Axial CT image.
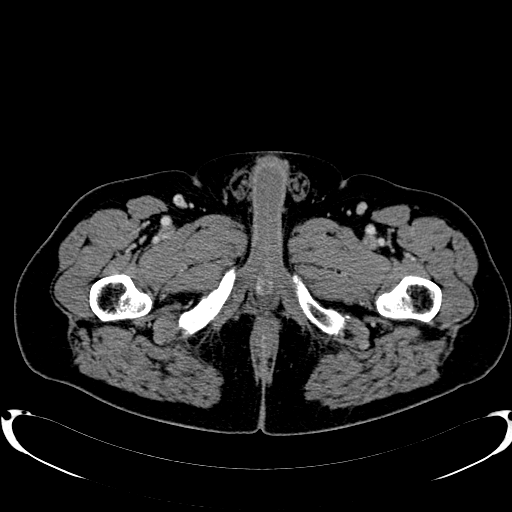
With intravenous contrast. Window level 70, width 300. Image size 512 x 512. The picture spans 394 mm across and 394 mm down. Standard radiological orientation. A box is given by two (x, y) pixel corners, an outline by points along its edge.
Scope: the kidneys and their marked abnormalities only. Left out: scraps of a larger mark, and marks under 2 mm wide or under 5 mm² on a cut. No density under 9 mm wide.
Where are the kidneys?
This slice is roughly 24 cm below the level of the kidneys and shows no kidney.
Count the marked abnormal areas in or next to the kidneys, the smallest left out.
None.